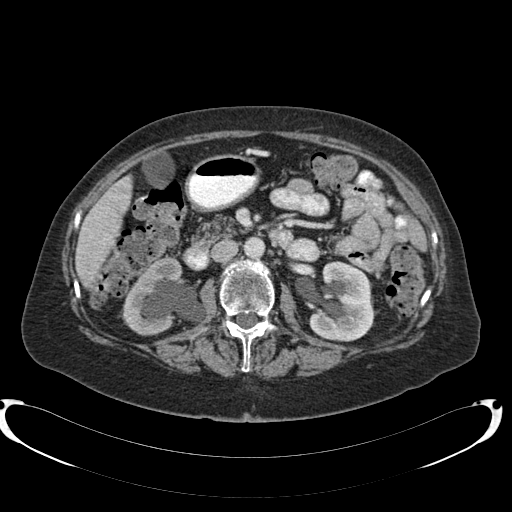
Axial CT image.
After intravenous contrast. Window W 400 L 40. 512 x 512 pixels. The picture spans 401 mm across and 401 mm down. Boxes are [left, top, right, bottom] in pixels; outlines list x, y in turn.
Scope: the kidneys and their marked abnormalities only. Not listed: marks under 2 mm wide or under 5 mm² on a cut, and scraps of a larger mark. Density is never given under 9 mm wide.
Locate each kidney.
Right kidney tissue: [121, 256, 183, 337]. Left kidney tissue: [308, 260, 376, 343], at the level of its middle third.
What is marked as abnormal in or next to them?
No focal abnormality is marked in either kidney on this image.